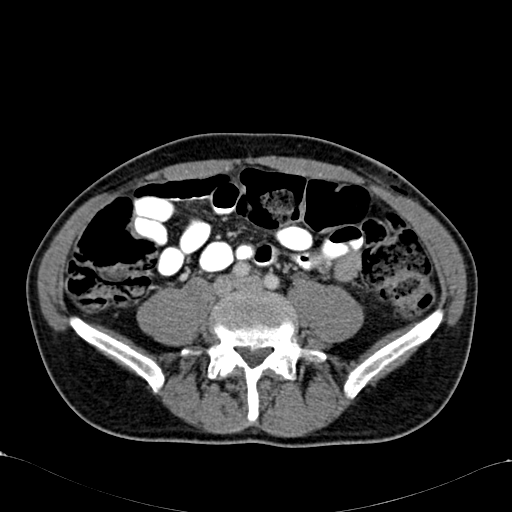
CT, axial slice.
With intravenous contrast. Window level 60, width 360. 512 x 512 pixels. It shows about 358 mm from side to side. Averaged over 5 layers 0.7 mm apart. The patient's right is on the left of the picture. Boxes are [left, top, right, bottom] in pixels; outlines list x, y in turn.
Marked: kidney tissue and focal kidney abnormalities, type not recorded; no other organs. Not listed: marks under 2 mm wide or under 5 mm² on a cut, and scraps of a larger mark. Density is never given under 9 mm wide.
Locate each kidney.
This slice is less than 3 cm below the level of the kidney and shows no kidney.
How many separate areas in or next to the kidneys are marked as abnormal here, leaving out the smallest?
None.